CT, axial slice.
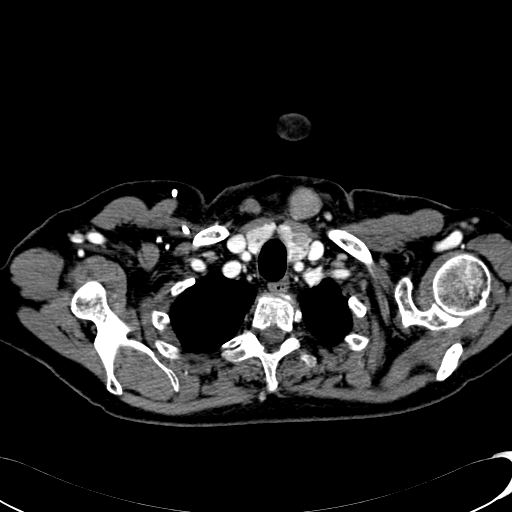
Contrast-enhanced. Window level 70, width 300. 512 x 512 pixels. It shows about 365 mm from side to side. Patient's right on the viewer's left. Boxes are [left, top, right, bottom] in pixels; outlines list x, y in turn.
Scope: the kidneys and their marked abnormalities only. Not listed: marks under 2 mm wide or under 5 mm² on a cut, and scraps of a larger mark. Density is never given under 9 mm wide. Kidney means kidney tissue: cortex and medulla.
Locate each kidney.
The slice lies above the level of the kidneys, by about 22 cm; no kidney tissue is cut.
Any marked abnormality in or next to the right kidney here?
No.
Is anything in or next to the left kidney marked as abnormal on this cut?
No.